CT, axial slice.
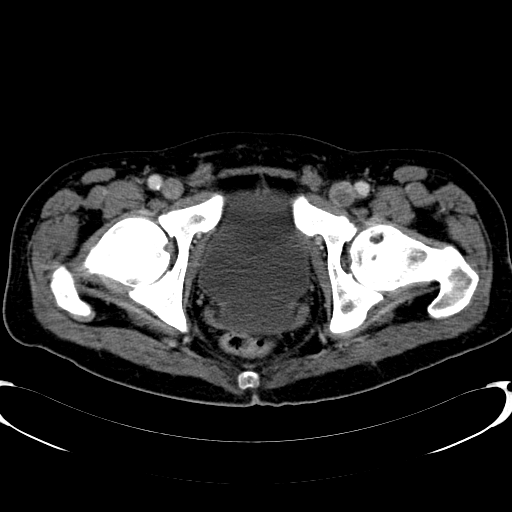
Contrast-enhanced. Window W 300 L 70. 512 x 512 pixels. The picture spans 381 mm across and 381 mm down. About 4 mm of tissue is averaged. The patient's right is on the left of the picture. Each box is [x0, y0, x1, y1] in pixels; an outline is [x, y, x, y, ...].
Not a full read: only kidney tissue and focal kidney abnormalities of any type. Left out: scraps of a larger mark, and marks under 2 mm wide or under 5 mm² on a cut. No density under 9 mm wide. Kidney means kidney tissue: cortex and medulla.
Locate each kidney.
This slice is roughly 20 cm below the level of the kidneys and shows no kidney.
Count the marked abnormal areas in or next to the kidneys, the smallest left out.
None.